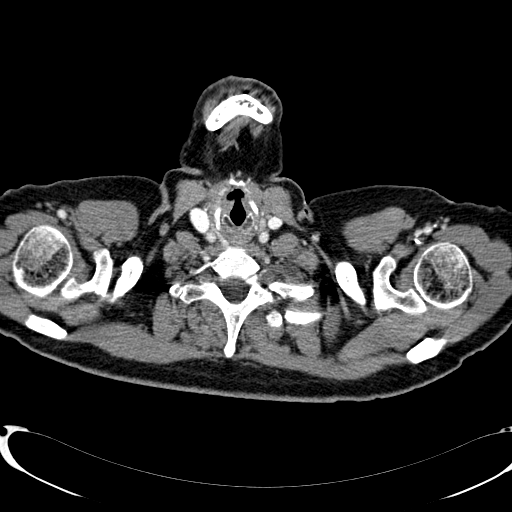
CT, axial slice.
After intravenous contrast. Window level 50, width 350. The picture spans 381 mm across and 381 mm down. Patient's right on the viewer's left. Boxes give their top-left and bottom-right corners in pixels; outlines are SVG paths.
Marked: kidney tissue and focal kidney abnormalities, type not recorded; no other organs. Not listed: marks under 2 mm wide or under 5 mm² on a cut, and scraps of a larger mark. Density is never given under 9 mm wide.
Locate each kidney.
No kidney is on this slice, which lies about 27 cm above the level of the kidneys.
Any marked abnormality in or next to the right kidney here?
No.
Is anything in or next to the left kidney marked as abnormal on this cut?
No.